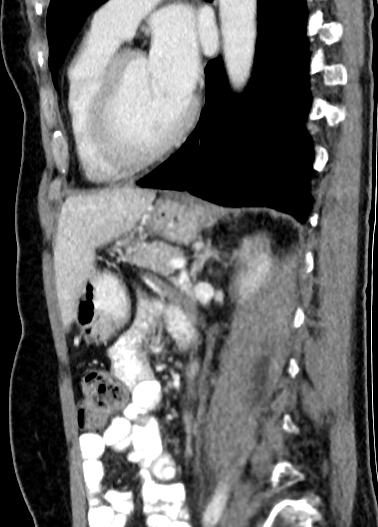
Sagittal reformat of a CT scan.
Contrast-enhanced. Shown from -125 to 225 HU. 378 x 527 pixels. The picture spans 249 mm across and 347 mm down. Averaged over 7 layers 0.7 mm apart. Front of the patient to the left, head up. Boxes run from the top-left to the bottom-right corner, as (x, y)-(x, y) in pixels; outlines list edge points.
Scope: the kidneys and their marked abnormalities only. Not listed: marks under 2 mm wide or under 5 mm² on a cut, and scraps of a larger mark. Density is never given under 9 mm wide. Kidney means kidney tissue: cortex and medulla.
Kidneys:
Left kidney (236, 237)-(272, 296).
The left kidney shows no marked focal abnormality here.